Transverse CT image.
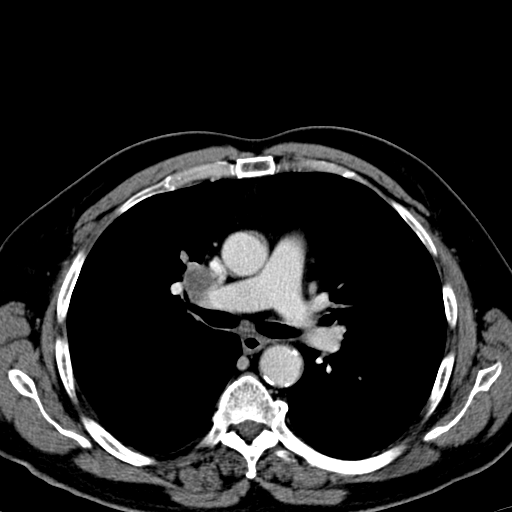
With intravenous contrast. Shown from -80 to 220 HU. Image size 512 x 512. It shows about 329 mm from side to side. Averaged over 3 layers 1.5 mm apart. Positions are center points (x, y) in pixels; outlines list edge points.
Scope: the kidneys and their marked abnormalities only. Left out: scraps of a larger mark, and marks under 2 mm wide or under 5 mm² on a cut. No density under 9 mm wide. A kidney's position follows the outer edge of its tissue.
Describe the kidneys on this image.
No kidney is on this slice, which lies about 13 cm above the level of the kidneys.